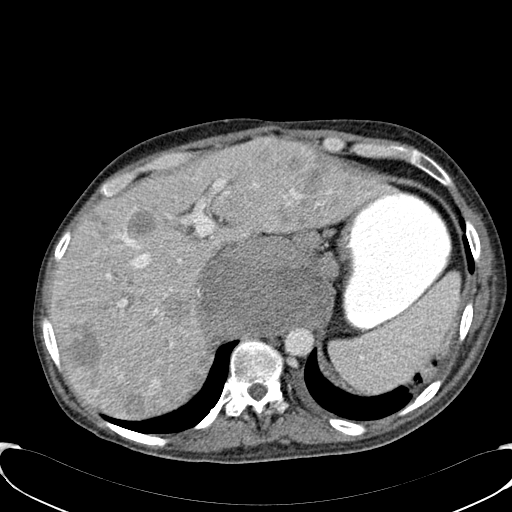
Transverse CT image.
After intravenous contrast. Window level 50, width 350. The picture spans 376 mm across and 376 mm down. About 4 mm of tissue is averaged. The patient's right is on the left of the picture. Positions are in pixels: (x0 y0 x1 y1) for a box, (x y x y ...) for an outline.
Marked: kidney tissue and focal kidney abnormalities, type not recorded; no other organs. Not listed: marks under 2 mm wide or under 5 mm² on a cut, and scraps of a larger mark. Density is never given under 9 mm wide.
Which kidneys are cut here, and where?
This slice is roughly 3 cm above the level of the kidneys and shows no kidney.
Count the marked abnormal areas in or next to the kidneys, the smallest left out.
None.